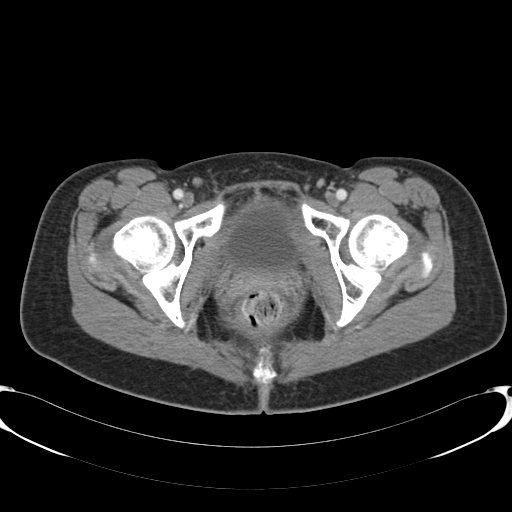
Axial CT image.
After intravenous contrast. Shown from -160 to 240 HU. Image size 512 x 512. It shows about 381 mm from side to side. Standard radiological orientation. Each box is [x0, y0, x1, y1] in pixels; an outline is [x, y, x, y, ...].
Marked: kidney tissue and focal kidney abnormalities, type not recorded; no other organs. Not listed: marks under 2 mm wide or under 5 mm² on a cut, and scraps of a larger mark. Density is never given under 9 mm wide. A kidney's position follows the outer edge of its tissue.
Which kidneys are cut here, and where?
The slice lies below the level of the kidneys, by roughly 16 cm; no kidney tissue is cut.
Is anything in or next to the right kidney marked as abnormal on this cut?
No.
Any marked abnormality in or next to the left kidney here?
No.